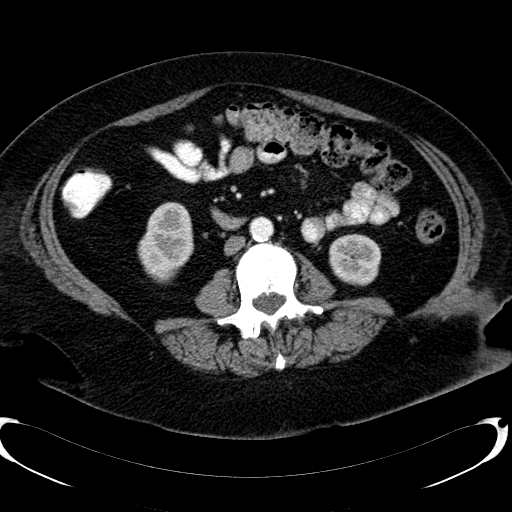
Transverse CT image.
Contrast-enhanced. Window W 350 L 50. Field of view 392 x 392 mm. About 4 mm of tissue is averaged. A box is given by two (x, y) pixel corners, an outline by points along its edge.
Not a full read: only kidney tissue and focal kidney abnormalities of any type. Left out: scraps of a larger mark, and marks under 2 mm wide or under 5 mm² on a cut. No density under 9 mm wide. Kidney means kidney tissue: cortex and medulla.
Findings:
The right renal parenchyma is at (137, 200)-(195, 283). The left renal parenchyma is at (328, 233)-(383, 287), cut through its lower pole.
No focal abnormality is marked in either kidney on this image.